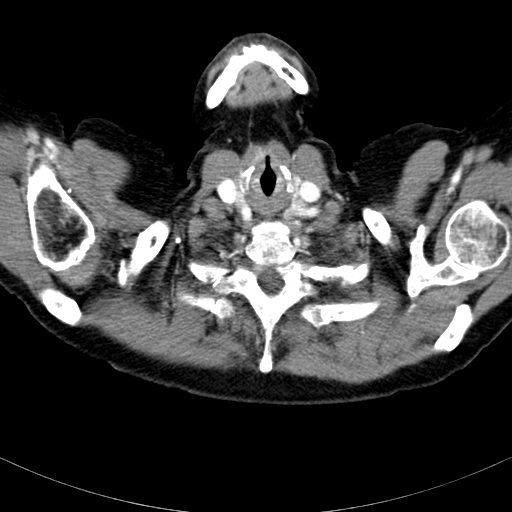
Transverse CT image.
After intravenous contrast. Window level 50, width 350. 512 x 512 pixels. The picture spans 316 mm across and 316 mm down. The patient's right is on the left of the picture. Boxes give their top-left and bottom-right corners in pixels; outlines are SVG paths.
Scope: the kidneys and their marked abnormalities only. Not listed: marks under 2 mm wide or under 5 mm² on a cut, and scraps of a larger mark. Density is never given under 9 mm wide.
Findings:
No kidney is on this slice, which lies about 19 cm above the level of the kidneys.